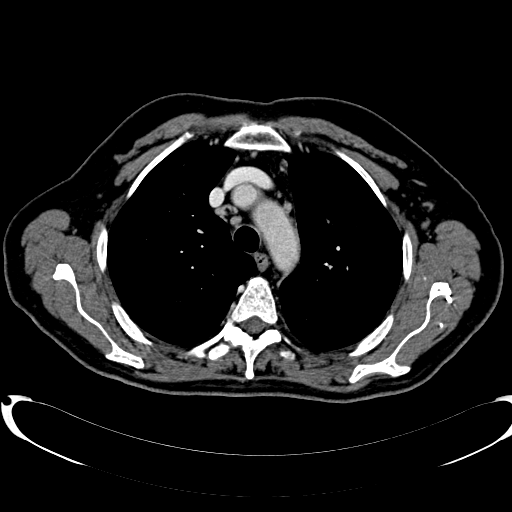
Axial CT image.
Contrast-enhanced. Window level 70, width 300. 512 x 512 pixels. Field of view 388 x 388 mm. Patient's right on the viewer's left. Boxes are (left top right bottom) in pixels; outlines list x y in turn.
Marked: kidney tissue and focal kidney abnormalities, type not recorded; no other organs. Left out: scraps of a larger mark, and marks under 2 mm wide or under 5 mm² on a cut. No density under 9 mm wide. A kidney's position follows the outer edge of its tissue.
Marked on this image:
No kidney is on this slice, which lies roughly 23 cm above the level of the kidneys.